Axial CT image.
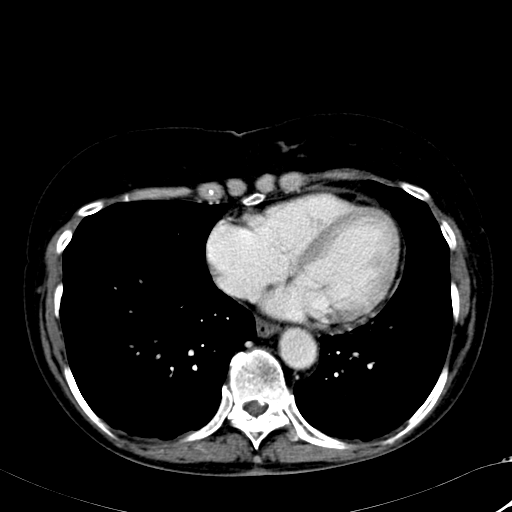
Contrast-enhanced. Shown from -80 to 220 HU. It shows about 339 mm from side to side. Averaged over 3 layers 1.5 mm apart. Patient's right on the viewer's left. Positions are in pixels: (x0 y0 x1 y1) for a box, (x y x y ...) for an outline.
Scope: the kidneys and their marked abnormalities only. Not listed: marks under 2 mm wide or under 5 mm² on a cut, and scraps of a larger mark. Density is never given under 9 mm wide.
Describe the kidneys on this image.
This slice is about 7 cm above the level of the kidney and shows no kidney.